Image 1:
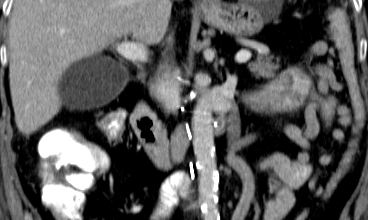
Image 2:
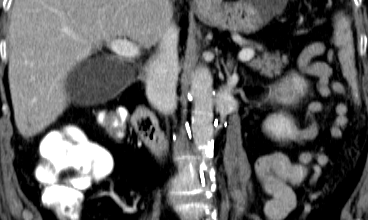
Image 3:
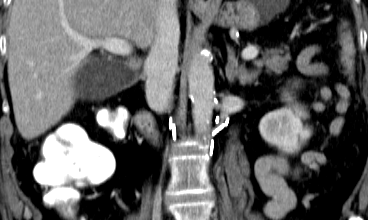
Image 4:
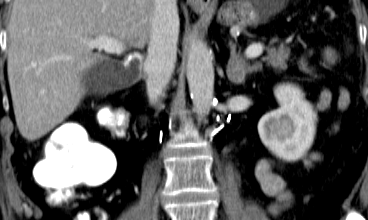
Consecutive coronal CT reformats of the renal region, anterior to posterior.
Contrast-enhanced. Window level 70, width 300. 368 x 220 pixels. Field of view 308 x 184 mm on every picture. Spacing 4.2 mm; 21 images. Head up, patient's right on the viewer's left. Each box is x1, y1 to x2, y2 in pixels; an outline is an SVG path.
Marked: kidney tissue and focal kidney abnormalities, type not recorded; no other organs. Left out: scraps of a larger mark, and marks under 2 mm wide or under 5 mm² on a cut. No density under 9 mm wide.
Left kidney: first seen on image 2. On image 3, left kidney x1=257 y1=102 x2=312 y2=156. No abnormality is marked on images 1 to 4.
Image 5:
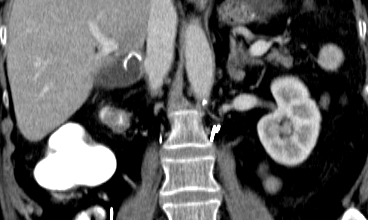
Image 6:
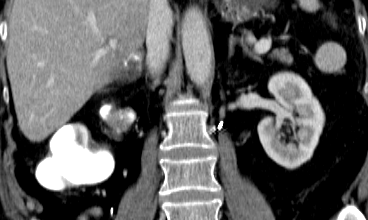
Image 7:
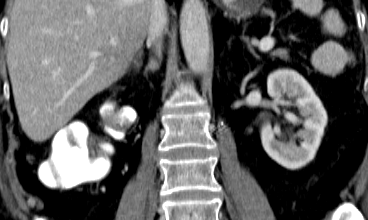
On image 7, left kidney outline M282 68L296 70L306 79L323 103L328 116V123L326 125L324 135L316 155L310 163L300 170H287L281 166L273 159H271L264 150L262 145L261 130L262 127L266 125L273 127L279 140L287 145H298L300 143L298 132L304 127V118L301 115L294 100L286 98L276 100L272 98L268 92L267 78L269 74L275 70Z. The left kidney shows a marked area that goes on past image 7.
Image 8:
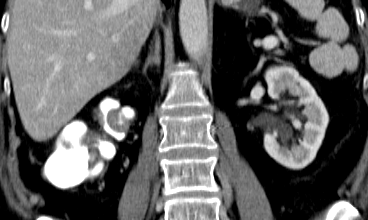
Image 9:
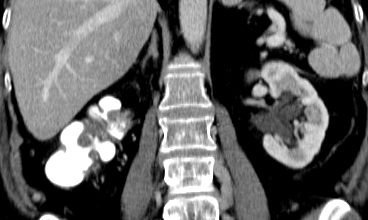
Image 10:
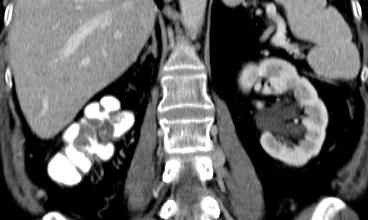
On image 10, left kidney outline M268 58L283 59L291 63L302 77H305L311 82L316 89L318 96L322 100L328 111L329 121L326 128L325 139L322 148L318 154L304 166H289L277 159L272 158L264 150L261 144V136L264 131H269L276 137L281 138L290 146L297 145L304 136V110L299 105L298 101L293 94L289 91L276 94L265 78H264L261 82H257L249 91H243L239 86V77L245 66L249 64H257Z. Marked area at the sinus of the left kidney, on images 8 to 10, widest on image 9 at x1=276 y1=94 x2=294 y2=103; like every area marked in the sinus, possibly part of the collecting system rather than a lesion. A further marked area on the left goes on past image 10.
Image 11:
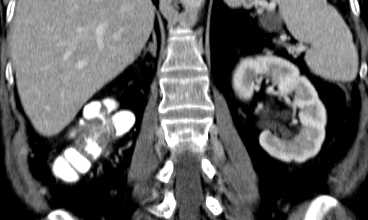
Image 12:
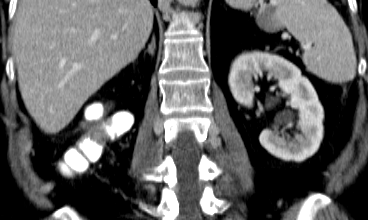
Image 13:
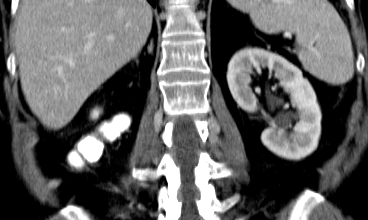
Image 11: left kidney outline M269 54L279 56L293 63L298 68L299 72L311 82L313 87L317 91L318 96L326 110L325 138L323 144L317 155L311 159H308L304 163H295L294 160H293L291 163H283L278 159H275L272 156H270L262 147L259 141V137L264 129H268L273 134H276L281 138H286L289 140H291L300 133L302 125L300 122L299 110L294 109L293 107V95L277 88L269 77H264L261 82H257L254 85V93L248 101L240 99L233 88V73L242 59L249 57L253 58L256 56Z. Abnormality of the left kidney, posterior lower pole, seen on image 12, point (292, 160); marked on only a few slices. Another marked area on the left continues beyond image 13.
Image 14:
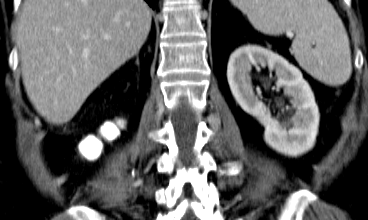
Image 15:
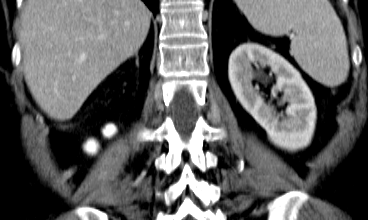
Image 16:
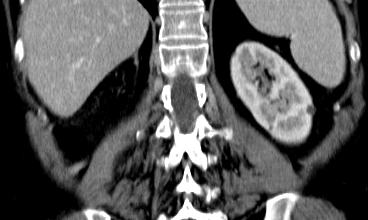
Image 16: left kidney x1=229 y1=39 x2=315 y2=145. Area marked in the left renal sinus, on images 7 to 14, widest on image 9 at outline M274 104H284L287 106H298L295 109L298 112L294 114L300 118H292L286 121L287 122L296 126L295 129L290 130L291 136L288 139L279 138L281 136L277 133H272L266 129H260L256 127L254 125L255 120L253 118H250L257 116L260 113L267 111L268 110L266 109H263L271 107Z; attenuation near 10 HU, near water density, hypodense to the adjacent parenchyma (105 HU). Area marked in the left renal sinus, seen from image 13 to 15; on image 14 it is at point (266, 84); drawn on only a few slices. Abnormality of the left kidney, on image 16 at x1=268 y1=124 x2=274 y2=131; under 5 mm on this cut. Another marked area on the left continues beyond image 16.
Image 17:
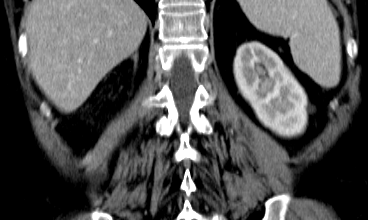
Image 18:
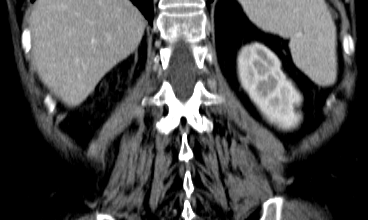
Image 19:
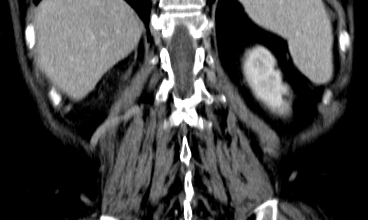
Image 17: left kidney x1=231 y1=39 x2=311 y2=139. The left kidney has an abnormality of 9 x 8 mm, posterolateral mid portion, on images 16 to 17, widest on image 17 at x1=305 y1=103 x2=317 y2=115.
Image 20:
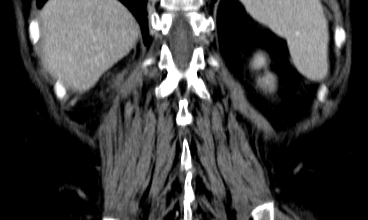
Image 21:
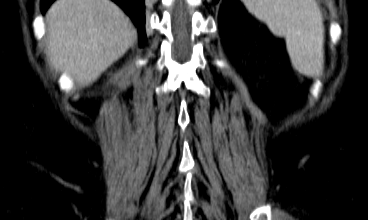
No abnormality is marked on images 20 to 21. Left kidney: last seen on image 20.
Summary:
The right renal fossa holds no kidney.
Left kidney: about 12.5 cm long, about 200 mL of kidney tissue, six marked areas.